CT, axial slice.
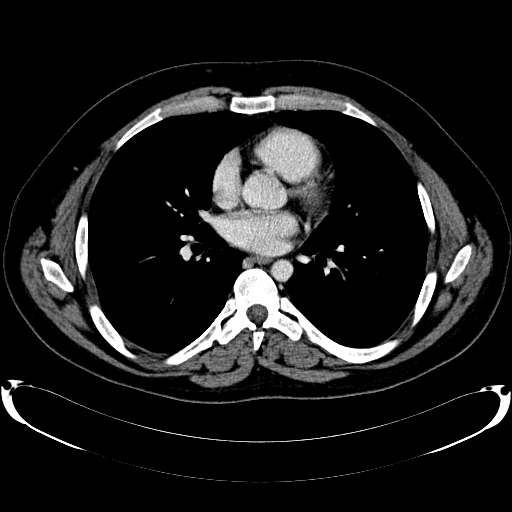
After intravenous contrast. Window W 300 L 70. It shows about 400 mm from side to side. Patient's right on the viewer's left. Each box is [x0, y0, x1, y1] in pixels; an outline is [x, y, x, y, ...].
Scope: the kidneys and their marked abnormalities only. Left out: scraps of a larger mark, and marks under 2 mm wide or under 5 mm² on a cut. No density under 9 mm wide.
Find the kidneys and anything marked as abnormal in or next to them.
The slice lies above the level of the kidneys, by roughly 15 cm; no kidney tissue is cut.